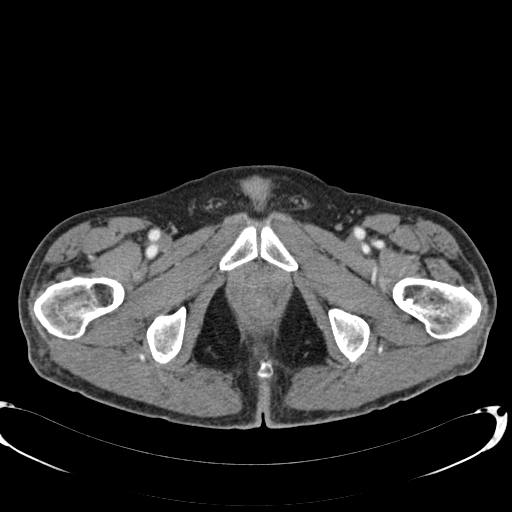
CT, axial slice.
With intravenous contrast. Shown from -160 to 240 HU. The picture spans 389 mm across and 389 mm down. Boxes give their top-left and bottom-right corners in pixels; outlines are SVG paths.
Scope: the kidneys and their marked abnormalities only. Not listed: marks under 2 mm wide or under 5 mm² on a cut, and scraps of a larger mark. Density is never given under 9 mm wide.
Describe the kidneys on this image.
This slice is about 21 cm below the level of the kidney and shows no kidney.